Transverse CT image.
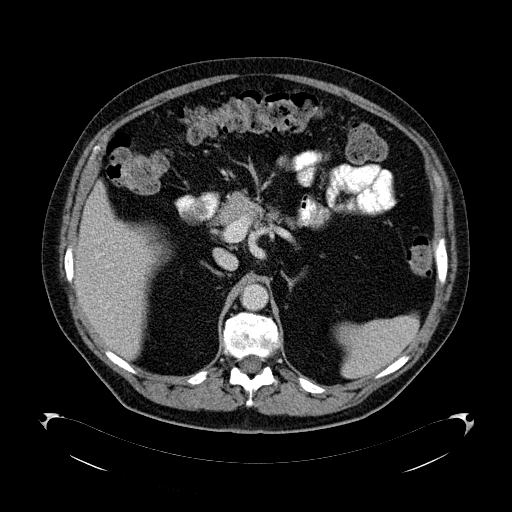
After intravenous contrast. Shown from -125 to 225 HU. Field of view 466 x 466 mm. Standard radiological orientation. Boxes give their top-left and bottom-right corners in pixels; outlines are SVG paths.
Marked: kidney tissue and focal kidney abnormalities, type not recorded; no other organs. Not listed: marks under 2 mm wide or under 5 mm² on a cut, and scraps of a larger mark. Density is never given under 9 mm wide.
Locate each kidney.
This slice is less than 3 cm above the level of the kidneys and shows no kidney.
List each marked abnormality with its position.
None.